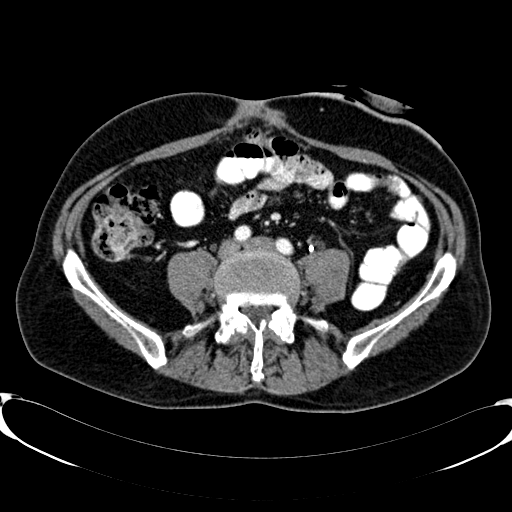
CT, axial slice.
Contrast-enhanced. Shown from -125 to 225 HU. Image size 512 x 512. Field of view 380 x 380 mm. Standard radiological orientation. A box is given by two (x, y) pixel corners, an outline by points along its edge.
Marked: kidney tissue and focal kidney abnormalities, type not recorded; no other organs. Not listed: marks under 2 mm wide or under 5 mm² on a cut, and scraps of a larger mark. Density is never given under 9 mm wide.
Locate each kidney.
This slice is about 5 cm below the level of the kidneys and shows no kidney.
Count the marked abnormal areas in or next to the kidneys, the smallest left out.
None.